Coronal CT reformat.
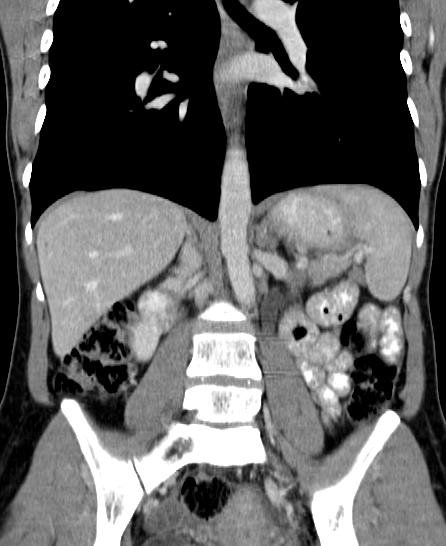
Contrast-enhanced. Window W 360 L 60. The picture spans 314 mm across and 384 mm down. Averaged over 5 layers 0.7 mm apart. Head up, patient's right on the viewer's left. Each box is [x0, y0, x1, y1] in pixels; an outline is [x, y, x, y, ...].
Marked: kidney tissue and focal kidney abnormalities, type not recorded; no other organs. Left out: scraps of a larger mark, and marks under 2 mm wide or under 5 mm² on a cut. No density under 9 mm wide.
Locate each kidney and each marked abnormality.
Right kidney tissue: [130, 314, 161, 363]. No left kidney on this image.
The right kidney shows no marked focal abnormality here.